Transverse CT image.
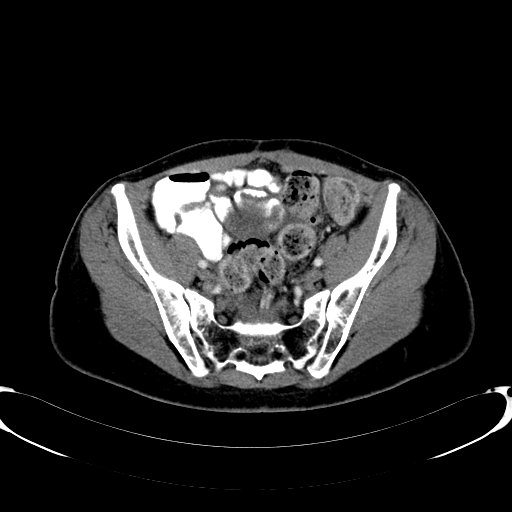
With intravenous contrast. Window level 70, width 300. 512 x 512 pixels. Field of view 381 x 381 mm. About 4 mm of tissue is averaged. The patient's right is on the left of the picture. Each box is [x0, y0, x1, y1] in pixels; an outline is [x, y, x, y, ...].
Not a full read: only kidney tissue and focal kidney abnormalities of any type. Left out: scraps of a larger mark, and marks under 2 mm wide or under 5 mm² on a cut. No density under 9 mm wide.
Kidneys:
No kidney is on this slice, which lies about 8 cm below the level of the kidneys.